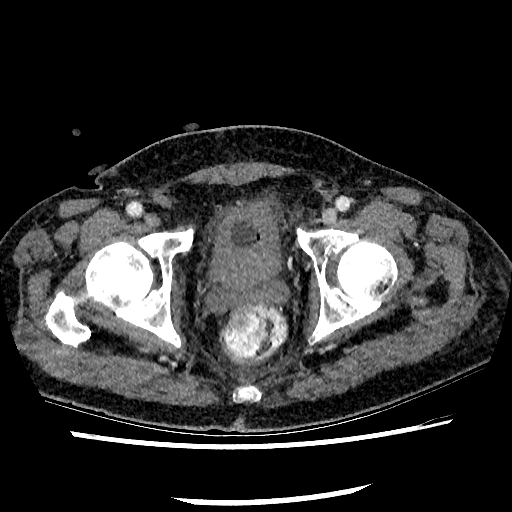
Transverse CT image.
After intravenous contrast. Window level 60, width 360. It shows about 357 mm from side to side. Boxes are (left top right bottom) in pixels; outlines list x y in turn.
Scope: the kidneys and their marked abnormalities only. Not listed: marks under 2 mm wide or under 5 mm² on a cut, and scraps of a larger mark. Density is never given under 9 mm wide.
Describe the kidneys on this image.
This slice is roughly 11 cm below the level of the kidneys and shows no kidney.